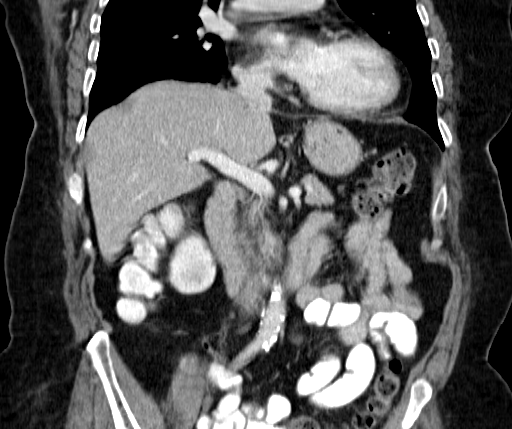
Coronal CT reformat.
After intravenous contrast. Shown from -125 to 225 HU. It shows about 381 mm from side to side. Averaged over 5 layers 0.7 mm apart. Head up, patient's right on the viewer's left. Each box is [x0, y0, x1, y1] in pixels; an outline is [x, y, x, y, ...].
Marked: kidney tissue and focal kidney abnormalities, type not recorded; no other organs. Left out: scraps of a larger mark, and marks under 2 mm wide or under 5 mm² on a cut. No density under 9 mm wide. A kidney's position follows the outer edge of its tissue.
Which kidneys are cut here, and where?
The right renal parenchyma is at [166, 232, 218, 298]. No left kidney on this image.
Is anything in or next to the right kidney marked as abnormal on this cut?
No. No focal abnormality is marked in the right kidney on this image.
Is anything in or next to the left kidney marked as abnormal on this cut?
No.